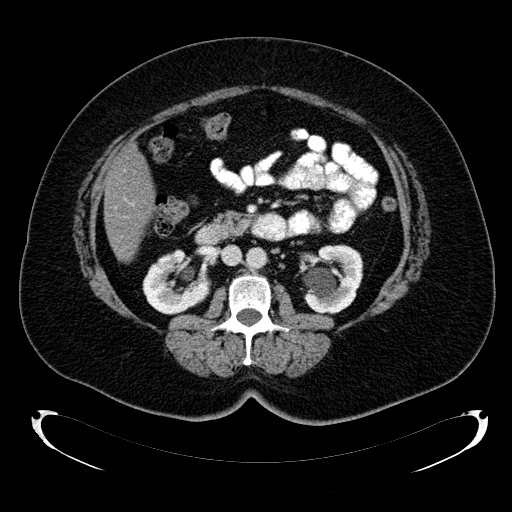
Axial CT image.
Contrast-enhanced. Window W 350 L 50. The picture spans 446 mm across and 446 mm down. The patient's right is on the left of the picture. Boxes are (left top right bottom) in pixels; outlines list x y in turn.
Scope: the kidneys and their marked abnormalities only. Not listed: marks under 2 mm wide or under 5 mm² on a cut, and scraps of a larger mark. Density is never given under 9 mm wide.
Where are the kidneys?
Right kidney tissue: (141 248 212 316); the slice crosses its mid portion. Left kidney tissue: outline (326 246 350 247 357 251 360 257 362 258 363 263 362 280 360 281 360 284 356 291 354 301 346 309 333 314 326 312 320 313 313 310 305 302 304 297 310 292 322 297 328 296 333 293 341 284 341 278 344 276 342 266 336 260 322 259 319 256 319 250), cut through its mid portion.
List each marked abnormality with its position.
- Marked area at the sinus of the left kidney, at (306 267 336 294); possibly part of the collecting system rather than a lesion; about 10 HU inside, close to water in density.